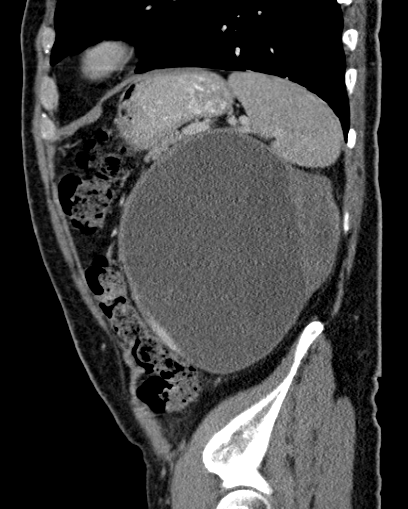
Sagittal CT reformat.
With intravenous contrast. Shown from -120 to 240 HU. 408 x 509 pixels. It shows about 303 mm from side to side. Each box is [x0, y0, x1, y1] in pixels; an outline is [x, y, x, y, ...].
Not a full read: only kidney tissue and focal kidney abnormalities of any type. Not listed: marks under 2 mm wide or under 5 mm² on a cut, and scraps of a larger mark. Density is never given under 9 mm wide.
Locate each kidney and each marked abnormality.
Left kidney tissue: in two parts, outline [138, 309, 141, 309, 147, 313, 155, 322, 158, 323, 159, 326, 163, 329, 164, 333, 169, 335, 170, 339, 173, 341, 176, 348, 179, 350, 178, 353, 149, 325, 140, 315] and outline [283, 162, 309, 172, 319, 179, 323, 177, 331, 182, 331, 195, 334, 197, 336, 208, 339, 214, 339, 228, 341, 238, 338, 251, 334, 260, 334, 264, 329, 274, 317, 289, 314, 289, 307, 271, 305, 262, 306, 246, 300, 236, 296, 223, 294, 205, 286, 179, 288, 170].
18.1 x 14.3 cm focal abnormality of the left kidney, outline [212, 129, 235, 130, 262, 142, 266, 145, 267, 150, 280, 159, 287, 167, 287, 182, 294, 204, 295, 217, 298, 228, 306, 245, 305, 260, 307, 270, 314, 286, 314, 291, 307, 303, 288, 332, 284, 335, 284, 338, 281, 342, 268, 355, 254, 365, 231, 373, 214, 373, 202, 369, 190, 363, 178, 354, 178, 351, 173, 342, 169, 339, 169, 337, 166, 334, 164, 334, 163, 330, 158, 326, 158, 324, 153, 322, 148, 315, 136, 306, 133, 298, 130, 279, 118, 248, 118, 233, 126, 205, 144, 174, 166, 151, 179, 144, 185, 138, 189, 138]; attenuation near 15 HU, near water density.